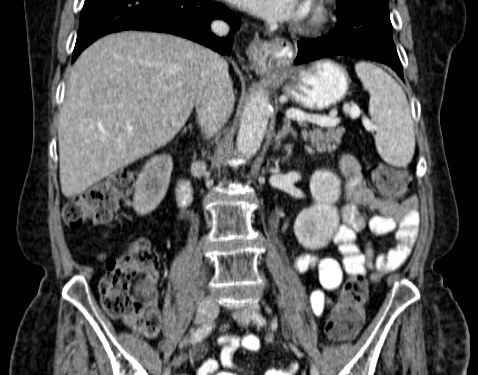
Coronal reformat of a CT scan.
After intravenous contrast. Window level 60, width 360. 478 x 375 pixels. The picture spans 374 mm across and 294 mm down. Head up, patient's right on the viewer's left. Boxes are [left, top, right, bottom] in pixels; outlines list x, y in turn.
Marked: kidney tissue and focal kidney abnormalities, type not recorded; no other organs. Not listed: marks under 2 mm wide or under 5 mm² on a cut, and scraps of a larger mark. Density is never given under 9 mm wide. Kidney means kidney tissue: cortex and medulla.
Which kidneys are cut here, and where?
Right kidney tissue: outline [157, 155, 169, 155, 172, 159, 170, 180, 161, 203, 159, 203, 148, 214, 142, 215, 134, 209, 133, 205, 135, 182, 139, 172, 145, 166, 146, 163]. Left kidney tissue: outline [319, 170, 327, 170, 332, 172, 338, 177, 338, 179, 341, 182, 340, 199, 337, 201, 336, 204, 340, 222, 336, 227, 336, 230, 333, 233, 327, 245, 322, 249, 306, 249, 298, 241, 295, 235, 294, 226, 295, 220, 298, 217, 300, 211, 302, 211, 306, 207, 310, 207, 315, 201, 310, 191, 310, 181, 312, 179, 313, 173].
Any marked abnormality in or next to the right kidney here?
No. No focal abnormality is marked in the right kidney on this image.
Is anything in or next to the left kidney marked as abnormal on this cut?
No. No focal abnormality is marked in the left kidney on this image.